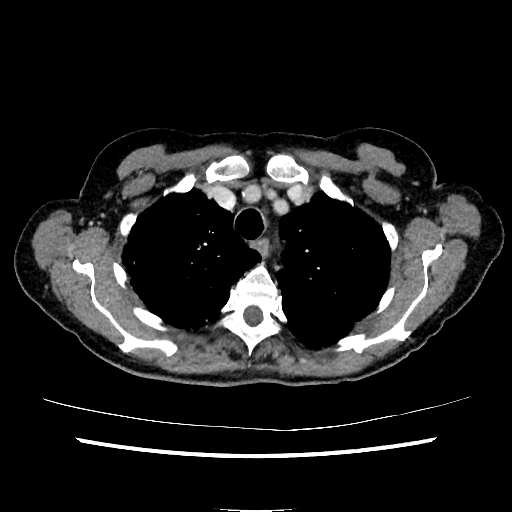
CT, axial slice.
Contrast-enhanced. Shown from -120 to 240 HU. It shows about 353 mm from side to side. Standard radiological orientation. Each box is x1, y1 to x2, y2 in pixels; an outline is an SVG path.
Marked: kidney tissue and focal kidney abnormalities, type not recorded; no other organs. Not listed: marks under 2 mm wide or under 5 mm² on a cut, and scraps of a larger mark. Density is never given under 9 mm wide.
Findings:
The slice lies above the level of the kidneys, by roughly 21 cm; no kidney tissue is cut.